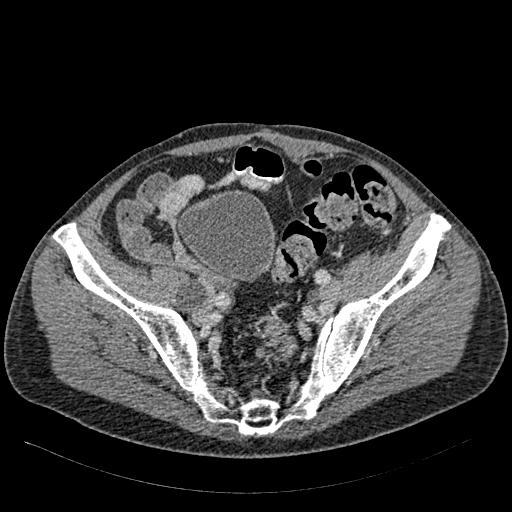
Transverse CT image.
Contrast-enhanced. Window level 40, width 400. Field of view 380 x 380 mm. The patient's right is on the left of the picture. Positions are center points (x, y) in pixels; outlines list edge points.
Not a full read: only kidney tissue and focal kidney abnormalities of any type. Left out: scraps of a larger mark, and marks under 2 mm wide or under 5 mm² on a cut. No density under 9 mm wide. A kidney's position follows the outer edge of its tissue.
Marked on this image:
This slice is about 9 cm below the level of the kidneys and shows no kidney.